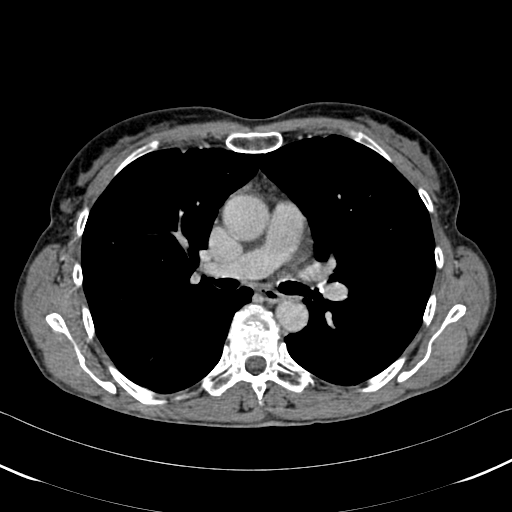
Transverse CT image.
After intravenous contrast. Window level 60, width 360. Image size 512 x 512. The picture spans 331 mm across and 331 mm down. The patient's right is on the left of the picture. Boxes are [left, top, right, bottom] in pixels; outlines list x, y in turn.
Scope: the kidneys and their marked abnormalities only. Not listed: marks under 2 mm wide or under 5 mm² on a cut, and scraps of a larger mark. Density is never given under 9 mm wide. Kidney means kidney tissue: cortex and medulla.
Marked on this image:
No kidney is on this slice, which lies roughly 15 cm above the level of the kidneys.